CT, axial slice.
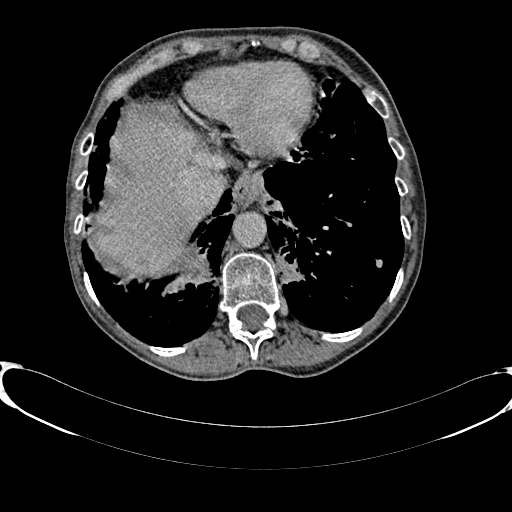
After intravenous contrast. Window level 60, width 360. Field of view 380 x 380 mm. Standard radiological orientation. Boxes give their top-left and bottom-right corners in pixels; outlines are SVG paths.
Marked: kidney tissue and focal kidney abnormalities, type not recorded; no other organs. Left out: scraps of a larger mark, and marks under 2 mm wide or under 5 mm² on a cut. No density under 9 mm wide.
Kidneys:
This slice is less than 3 cm above the level of the kidneys and shows no kidney.